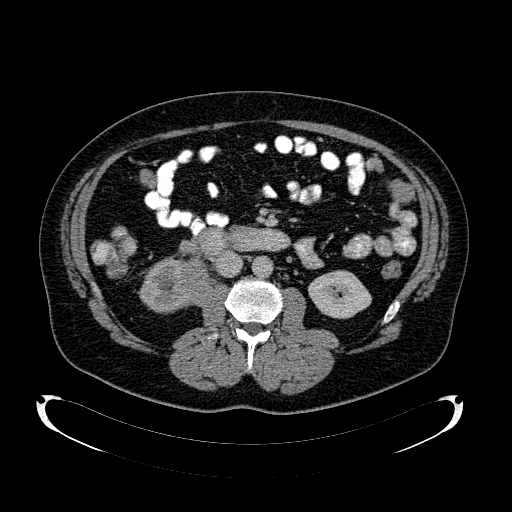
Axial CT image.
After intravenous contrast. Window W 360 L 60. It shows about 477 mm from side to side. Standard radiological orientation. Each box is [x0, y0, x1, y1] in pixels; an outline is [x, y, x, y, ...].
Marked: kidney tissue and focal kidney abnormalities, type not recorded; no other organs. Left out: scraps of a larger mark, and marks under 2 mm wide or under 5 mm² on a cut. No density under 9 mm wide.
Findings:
Right kidney tissue: in two parts, outline [168, 259, 175, 261, 191, 261, 186, 268, 182, 270, 183, 272, 180, 276, 180, 279, 182, 283, 179, 286, 182, 294, 192, 305, 181, 306, 170, 311, 159, 311, 148, 305, 141, 299, 141, 290, 151, 268, 156, 264] and [202, 284, 215, 307], at the level of its lower third. Left kidney [307, 269, 374, 321]; the slice crosses its lower third.
Lesion of the right kidney, medial part, 42 x 31 mm, outline [192, 260, 200, 260, 204, 264, 208, 269, 213, 282, 209, 286, 208, 296, 203, 305, 197, 305, 189, 302, 182, 295, 179, 285, 182, 282, 180, 280, 180, 275, 183, 271, 182, 269, 185, 268]; average density 65 HU, similar to the adjacent parenchyma (70 HU).
No focal abnormality is marked in the left kidney on this image.